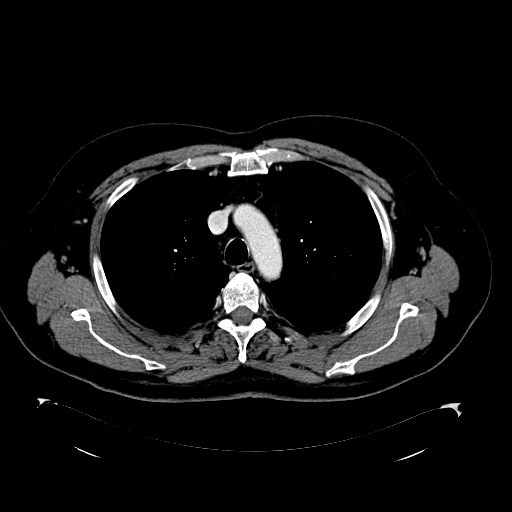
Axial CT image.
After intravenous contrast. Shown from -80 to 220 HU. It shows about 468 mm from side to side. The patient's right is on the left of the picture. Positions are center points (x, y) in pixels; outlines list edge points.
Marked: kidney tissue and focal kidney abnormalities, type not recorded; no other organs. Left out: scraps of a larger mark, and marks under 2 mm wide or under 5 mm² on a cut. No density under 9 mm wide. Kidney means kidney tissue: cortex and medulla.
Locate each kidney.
This slice is roughly 20 cm above the level of the kidneys and shows no kidney.
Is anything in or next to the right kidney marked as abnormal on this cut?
No.
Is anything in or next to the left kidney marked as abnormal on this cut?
No.